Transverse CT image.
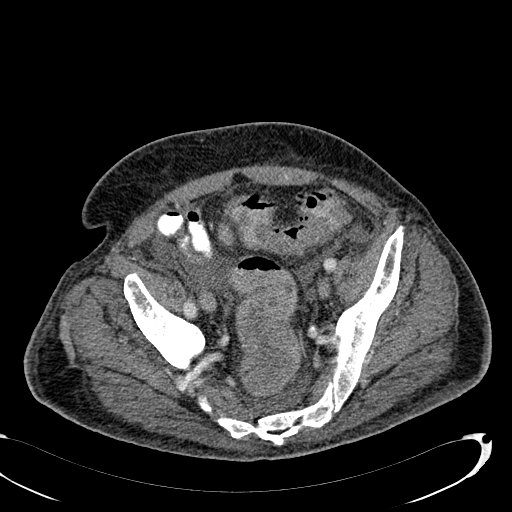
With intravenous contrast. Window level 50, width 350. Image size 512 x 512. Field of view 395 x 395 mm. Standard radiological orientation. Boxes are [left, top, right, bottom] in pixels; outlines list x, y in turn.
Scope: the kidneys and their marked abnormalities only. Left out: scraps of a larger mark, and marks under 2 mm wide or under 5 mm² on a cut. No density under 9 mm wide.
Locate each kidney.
The slice lies below the level of the kidneys, by about 7 cm; no kidney tissue is cut.
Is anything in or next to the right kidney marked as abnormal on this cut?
No.
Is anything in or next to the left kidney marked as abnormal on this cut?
No.